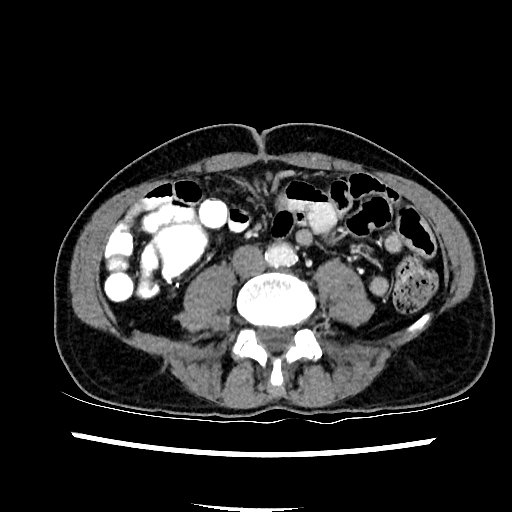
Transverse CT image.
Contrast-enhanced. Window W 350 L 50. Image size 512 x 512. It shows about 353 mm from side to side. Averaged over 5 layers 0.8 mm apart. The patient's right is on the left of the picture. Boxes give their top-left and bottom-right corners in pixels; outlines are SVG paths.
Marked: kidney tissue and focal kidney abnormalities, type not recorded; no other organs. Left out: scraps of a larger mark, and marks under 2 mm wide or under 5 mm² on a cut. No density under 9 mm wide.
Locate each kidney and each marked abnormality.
This slice is roughly 3 cm below the level of the kidneys and shows no kidney.